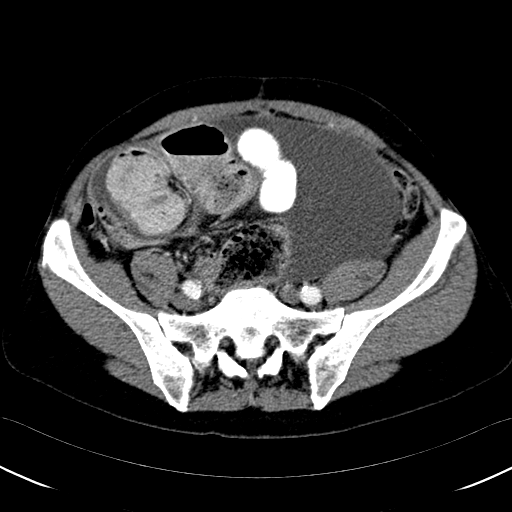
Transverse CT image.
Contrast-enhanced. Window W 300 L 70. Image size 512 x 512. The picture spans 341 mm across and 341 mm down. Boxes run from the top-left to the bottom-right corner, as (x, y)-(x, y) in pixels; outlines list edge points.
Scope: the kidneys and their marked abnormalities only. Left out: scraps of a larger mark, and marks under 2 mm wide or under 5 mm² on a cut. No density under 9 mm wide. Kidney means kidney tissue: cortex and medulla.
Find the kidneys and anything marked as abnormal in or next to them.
The slice lies below the level of the kidneys, by about 9 cm; no kidney tissue is cut.